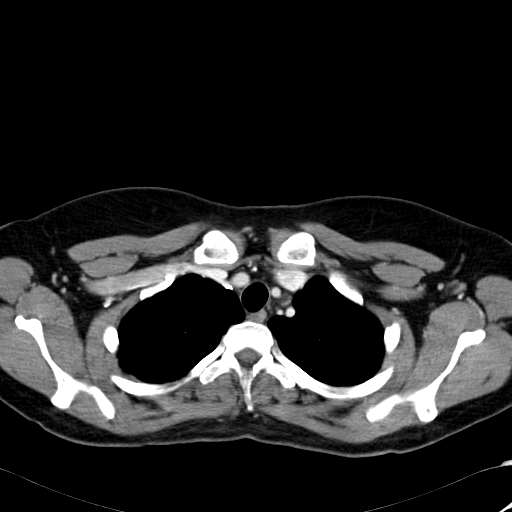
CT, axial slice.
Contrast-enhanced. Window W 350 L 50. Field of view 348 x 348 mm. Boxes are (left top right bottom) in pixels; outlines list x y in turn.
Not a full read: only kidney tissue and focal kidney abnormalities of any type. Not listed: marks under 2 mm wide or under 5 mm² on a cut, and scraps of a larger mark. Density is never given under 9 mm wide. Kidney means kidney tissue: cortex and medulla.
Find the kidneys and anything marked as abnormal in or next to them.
This slice is roughly 22 cm above the level of the kidneys and shows no kidney.